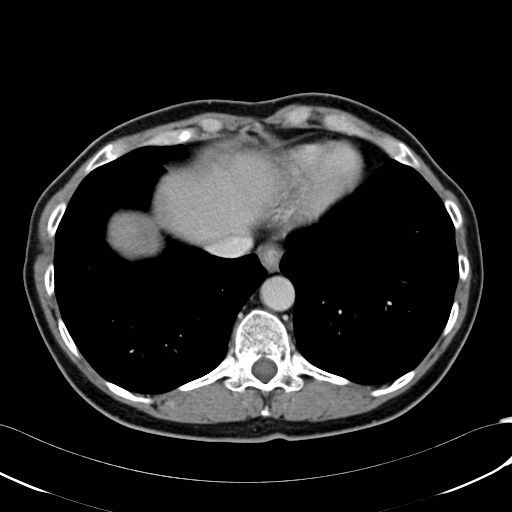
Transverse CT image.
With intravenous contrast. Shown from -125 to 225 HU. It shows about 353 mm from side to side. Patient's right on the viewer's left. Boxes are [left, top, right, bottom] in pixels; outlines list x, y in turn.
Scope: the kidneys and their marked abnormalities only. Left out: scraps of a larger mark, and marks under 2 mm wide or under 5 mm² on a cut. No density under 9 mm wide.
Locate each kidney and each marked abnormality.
The slice lies above the level of the kidneys, by about 4 cm; no kidney tissue is cut.